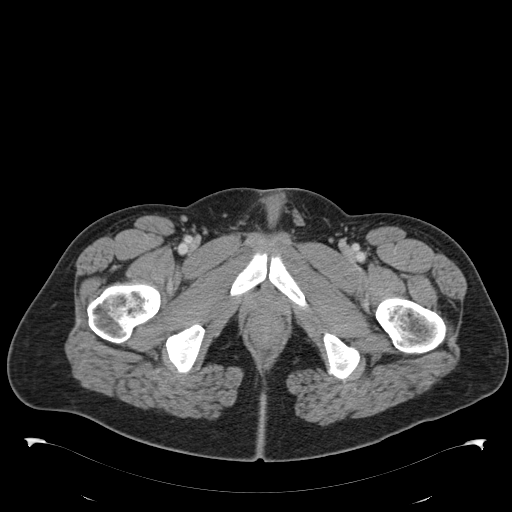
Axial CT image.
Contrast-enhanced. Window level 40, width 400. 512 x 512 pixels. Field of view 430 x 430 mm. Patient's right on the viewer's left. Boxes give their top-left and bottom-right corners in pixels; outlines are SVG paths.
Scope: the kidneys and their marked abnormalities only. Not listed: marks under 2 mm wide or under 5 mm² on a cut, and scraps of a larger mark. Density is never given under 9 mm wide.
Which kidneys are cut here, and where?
No kidney is on this slice, which lies about 24 cm below the level of the kidneys.
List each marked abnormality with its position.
None.